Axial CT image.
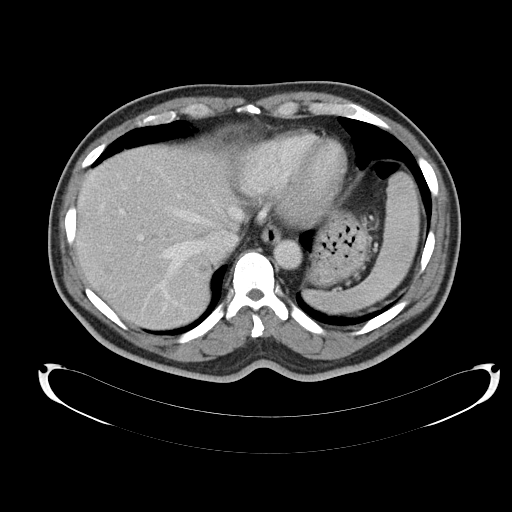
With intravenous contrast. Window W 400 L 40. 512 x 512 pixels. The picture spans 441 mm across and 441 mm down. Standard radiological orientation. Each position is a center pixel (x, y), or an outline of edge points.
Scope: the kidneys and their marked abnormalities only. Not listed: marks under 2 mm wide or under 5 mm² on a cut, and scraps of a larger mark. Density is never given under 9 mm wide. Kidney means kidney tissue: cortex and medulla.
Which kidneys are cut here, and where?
The slice lies above the level of the kidneys, by about 4 cm; no kidney tissue is cut.
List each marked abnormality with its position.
None.